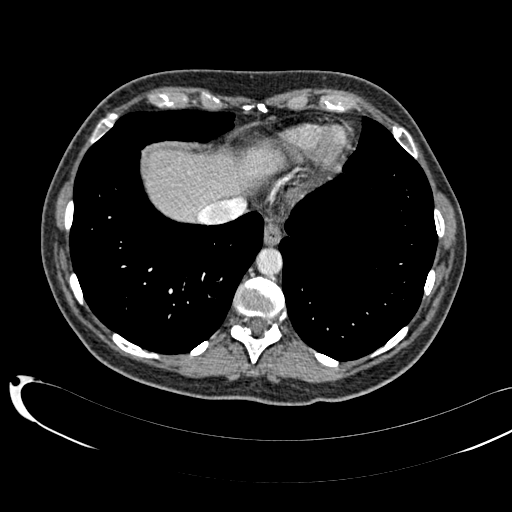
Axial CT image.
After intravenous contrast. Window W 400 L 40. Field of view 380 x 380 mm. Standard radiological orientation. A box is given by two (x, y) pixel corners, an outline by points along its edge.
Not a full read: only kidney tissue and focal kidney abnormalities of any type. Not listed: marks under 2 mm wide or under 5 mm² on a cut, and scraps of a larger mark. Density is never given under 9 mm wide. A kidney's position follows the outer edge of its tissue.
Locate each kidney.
No kidney is on this slice, which lies about 4 cm above the level of the kidneys.
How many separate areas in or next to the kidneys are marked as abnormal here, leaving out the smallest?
None.